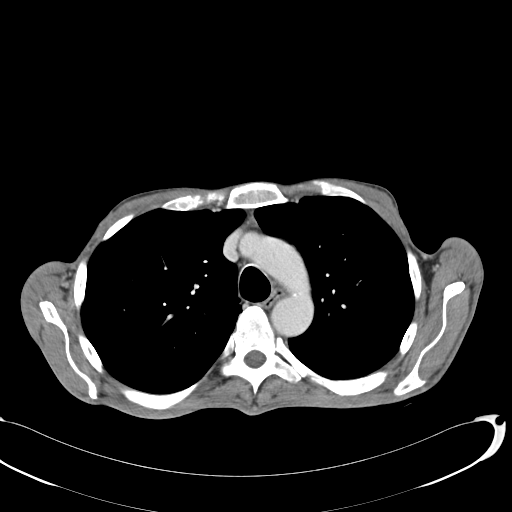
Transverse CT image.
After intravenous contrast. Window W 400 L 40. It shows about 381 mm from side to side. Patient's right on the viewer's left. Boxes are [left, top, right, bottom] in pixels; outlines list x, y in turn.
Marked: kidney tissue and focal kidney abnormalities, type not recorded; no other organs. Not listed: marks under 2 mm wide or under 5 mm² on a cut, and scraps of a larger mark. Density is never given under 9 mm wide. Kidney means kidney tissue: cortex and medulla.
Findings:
The slice lies above the level of the kidney, by roughly 25 cm; no kidney tissue is cut.